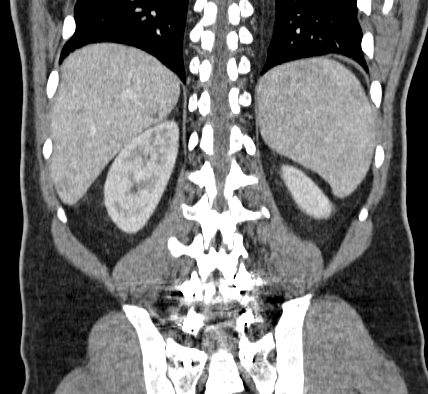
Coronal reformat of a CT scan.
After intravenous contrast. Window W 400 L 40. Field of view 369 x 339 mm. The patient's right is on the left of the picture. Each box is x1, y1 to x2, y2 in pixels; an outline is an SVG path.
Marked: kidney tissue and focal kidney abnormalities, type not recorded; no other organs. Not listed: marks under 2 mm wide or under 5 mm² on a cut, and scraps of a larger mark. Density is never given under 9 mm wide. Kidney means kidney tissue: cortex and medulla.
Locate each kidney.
Right kidney tissue: x1=102 y1=118 x2=181 y2=235. Left kidney tissue: x1=279 y1=163 x2=335 y2=220.
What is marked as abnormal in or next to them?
- The right kidney has a focal lesion of 6 mm, upper third, at x1=150 y1=131 x2=158 y2=140.
The left kidney shows no marked focal lesion here.